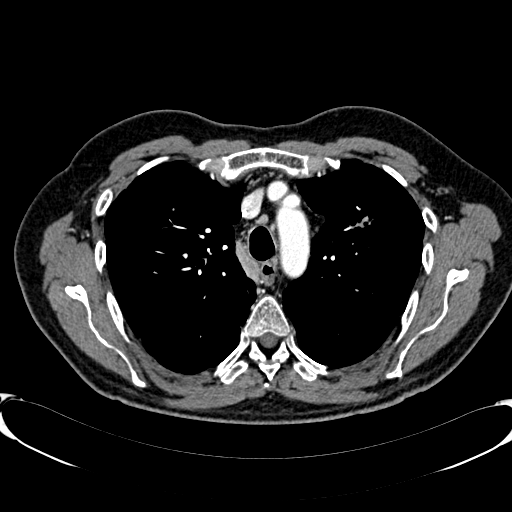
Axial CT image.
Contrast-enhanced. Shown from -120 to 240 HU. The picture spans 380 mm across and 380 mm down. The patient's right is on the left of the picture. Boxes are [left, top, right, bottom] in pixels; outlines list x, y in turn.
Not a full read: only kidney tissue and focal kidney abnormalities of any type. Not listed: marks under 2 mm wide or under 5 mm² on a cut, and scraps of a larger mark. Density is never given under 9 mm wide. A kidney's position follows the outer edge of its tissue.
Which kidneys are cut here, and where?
No kidney is on this slice, which lies roughly 23 cm above the level of the kidneys.
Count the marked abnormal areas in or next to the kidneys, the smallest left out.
None.